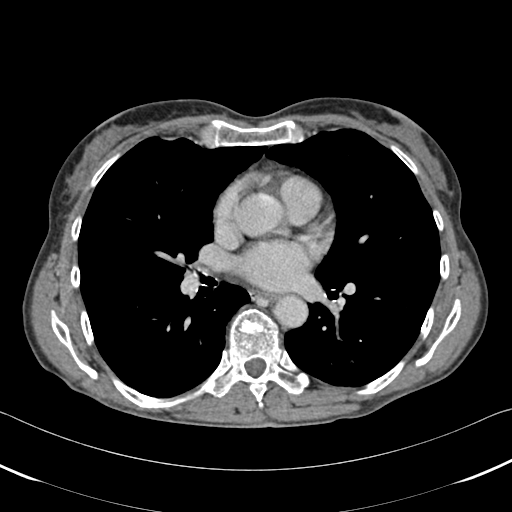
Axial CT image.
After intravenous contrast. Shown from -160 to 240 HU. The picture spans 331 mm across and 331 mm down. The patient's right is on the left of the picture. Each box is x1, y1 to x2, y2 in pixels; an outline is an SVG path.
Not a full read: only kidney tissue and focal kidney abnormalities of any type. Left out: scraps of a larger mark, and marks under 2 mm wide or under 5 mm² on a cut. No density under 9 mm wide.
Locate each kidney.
No kidney is on this slice, which lies about 12 cm above the level of the kidneys.
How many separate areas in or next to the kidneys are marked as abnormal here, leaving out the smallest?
None.